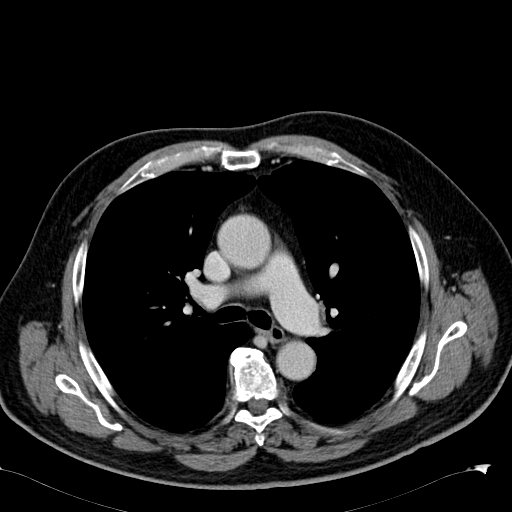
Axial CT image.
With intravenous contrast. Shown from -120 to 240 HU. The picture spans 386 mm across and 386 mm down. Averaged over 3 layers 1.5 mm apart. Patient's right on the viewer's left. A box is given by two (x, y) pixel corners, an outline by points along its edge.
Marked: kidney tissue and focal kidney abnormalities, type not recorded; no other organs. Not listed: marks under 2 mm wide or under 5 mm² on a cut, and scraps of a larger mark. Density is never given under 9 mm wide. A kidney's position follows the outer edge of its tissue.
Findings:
The slice lies above the level of the kidney, by about 20 cm; no kidney tissue is cut.